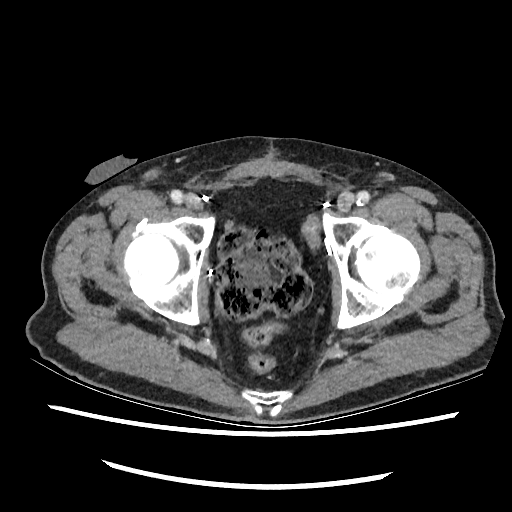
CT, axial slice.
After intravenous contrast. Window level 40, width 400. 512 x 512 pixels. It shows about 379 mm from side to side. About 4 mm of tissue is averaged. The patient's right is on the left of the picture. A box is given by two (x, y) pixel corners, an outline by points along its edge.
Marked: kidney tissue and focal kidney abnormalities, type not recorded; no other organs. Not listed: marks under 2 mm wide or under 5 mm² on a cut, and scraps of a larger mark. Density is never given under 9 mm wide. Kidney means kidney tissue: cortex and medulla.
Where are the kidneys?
This slice is roughly 17 cm below the level of the kidneys and shows no kidney.
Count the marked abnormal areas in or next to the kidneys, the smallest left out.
None.